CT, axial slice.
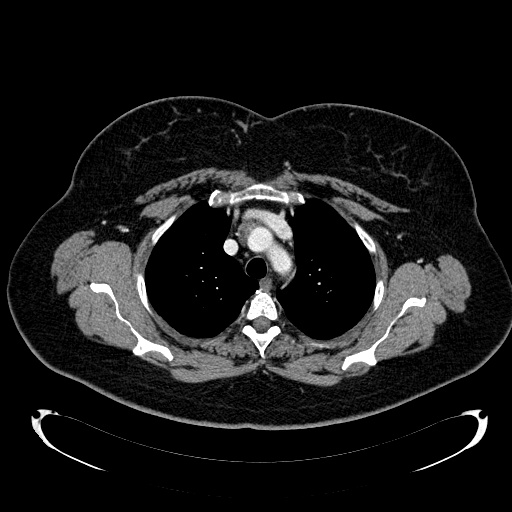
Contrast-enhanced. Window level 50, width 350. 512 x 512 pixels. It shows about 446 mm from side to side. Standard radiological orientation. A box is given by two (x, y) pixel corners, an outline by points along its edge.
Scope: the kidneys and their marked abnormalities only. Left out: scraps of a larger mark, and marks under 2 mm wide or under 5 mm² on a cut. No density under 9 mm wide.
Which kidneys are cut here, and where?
The slice lies above the level of the kidneys, by about 21 cm; no kidney tissue is cut.
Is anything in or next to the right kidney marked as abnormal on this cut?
No.
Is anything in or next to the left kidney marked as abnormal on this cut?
No.